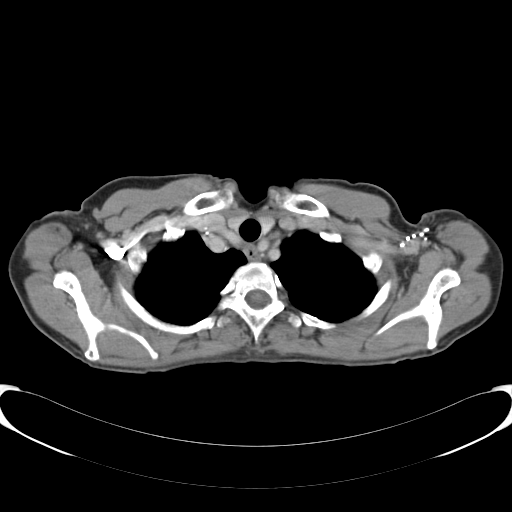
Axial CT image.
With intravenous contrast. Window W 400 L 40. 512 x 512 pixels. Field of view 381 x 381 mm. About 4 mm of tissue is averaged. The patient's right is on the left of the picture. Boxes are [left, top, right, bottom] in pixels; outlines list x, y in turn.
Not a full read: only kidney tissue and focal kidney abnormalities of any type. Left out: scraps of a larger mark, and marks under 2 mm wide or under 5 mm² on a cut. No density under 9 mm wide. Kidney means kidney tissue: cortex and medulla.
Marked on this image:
No kidney is on this slice, which lies roughly 22 cm above the level of the kidneys.